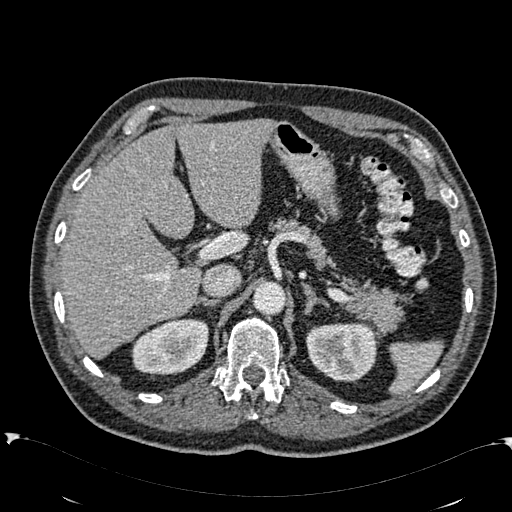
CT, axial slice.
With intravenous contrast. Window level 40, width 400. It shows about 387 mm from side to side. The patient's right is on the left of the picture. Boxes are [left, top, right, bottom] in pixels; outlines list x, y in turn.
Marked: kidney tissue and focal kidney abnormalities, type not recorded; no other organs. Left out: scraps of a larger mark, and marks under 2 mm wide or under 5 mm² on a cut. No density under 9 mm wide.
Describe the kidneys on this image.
Right kidney tissue: [130, 317, 210, 376], cut through its upper pole. Left kidney tissue: [305, 322, 378, 383]; the slice crosses its upper pole.
No abnormality is recorded in either kidney on this cut.